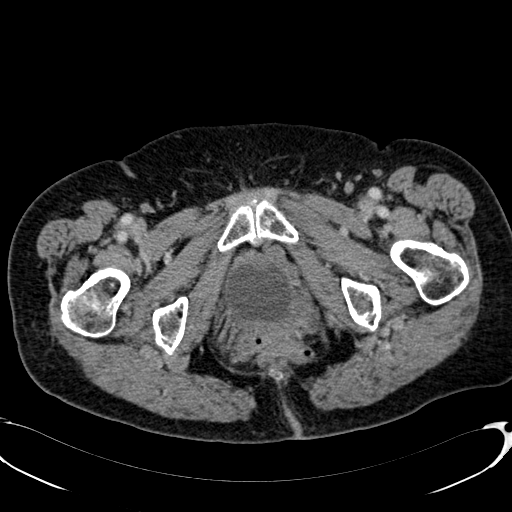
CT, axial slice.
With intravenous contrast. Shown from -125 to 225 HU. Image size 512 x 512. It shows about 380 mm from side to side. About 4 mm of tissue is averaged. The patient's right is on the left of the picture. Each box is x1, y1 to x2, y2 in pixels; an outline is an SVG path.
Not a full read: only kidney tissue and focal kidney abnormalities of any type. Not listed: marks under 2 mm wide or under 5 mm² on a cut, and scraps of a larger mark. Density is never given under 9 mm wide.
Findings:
No kidney is on this slice, which lies about 15 cm below the level of the kidneys.